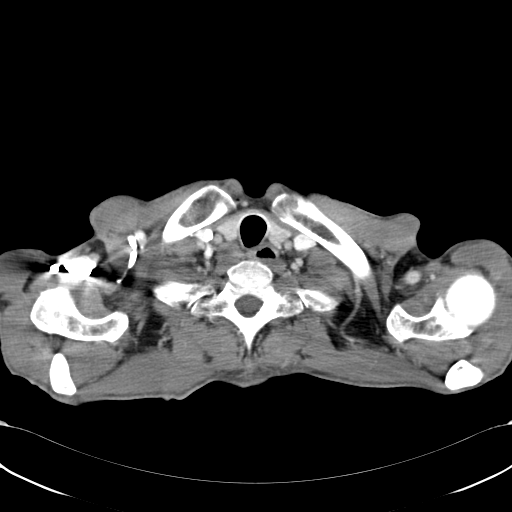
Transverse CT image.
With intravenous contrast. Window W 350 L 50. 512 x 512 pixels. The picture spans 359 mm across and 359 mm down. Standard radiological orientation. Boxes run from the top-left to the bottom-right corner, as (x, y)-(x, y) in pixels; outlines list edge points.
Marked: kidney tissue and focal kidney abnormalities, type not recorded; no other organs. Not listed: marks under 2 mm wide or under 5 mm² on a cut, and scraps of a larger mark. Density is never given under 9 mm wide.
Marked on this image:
No kidney is on this slice, which lies about 31 cm above the level of the kidney.